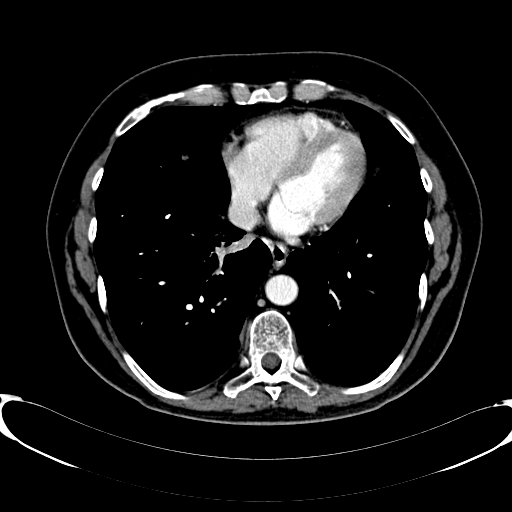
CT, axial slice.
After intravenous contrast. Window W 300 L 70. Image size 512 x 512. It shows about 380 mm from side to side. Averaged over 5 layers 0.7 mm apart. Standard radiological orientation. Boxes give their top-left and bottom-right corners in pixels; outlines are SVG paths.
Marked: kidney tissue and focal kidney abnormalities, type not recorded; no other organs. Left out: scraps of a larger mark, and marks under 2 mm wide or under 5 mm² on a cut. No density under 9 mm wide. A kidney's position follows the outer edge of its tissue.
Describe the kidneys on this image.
The slice lies above the level of the kidneys, by roughly 11 cm; no kidney tissue is cut.